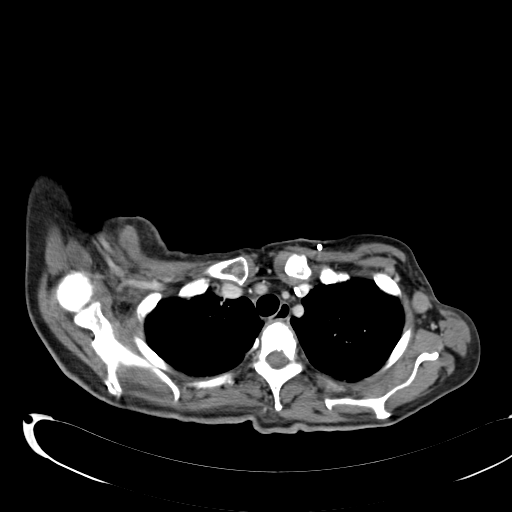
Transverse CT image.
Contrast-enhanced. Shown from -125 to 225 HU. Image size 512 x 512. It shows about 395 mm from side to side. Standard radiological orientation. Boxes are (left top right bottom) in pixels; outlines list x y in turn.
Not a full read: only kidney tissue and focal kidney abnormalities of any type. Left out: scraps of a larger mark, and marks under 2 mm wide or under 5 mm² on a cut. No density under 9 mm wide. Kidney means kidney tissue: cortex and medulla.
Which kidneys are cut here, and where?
No kidney is on this slice, which lies about 18 cm above the level of the kidneys.
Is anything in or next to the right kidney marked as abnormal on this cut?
No.
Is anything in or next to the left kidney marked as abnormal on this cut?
No.